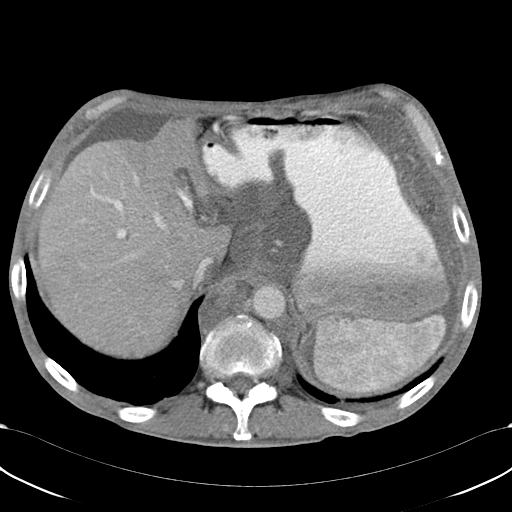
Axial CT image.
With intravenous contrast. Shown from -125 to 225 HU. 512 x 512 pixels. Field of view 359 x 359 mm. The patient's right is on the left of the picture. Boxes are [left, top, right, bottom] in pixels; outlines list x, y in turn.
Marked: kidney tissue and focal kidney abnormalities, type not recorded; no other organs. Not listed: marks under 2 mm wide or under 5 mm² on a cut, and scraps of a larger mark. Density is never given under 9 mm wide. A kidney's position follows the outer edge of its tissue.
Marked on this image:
No kidney is on this slice, which lies about 4 cm above the level of the kidney.